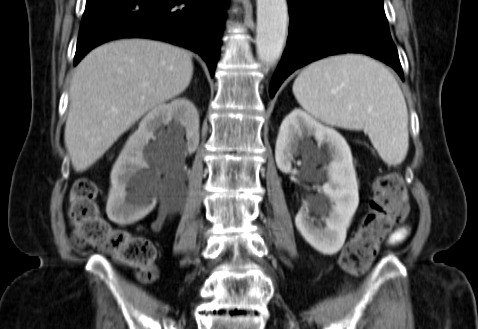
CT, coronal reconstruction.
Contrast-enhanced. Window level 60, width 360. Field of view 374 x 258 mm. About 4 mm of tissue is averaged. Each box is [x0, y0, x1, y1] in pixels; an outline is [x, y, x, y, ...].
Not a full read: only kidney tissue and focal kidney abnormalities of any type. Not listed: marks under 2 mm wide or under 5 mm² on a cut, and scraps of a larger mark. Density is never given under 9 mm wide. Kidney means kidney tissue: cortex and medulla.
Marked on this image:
Right kidney tissue: outline [181, 96, 184, 96, 194, 105, 199, 115, 199, 144, 197, 149, 195, 151, 187, 152, 184, 130, 181, 126, 177, 126, 174, 123, 171, 123, 168, 126, 163, 127, 151, 142, 152, 145, 146, 151, 146, 168, 130, 179, 126, 194, 126, 198, 130, 205, 143, 205, 152, 199, 156, 199, 155, 207, 143, 218, 132, 224, 120, 226, 112, 222, 107, 214, 106, 207, 111, 184, 110, 175, 115, 162, 128, 140, 148, 112, 156, 107, 159, 107, 163, 103, 169, 103]. Left kidney tissue: outline [296, 108, 306, 111, 309, 115, 324, 125, 330, 126, 345, 138, 350, 147, 352, 159, 355, 165, 356, 176, 359, 184, 359, 203, 347, 230, 344, 245, 337, 253, 333, 255, 325, 255, 314, 249, 301, 235, 295, 222, 296, 215, 301, 210, 308, 213, 309, 217, 313, 220, 316, 225, 323, 226, 325, 224, 325, 217, 331, 205, 327, 197, 323, 193, 323, 186, 328, 176, 327, 169, 330, 161, 327, 154, 326, 146, 322, 143, 319, 144, 316, 138, 310, 136, 309, 138, 300, 143, 298, 153, 292, 162, 291, 170, 289, 173, 282, 172, 276, 164, 276, 141, 281, 123, 283, 119].
No focal abnormality is marked in either kidney on this image.